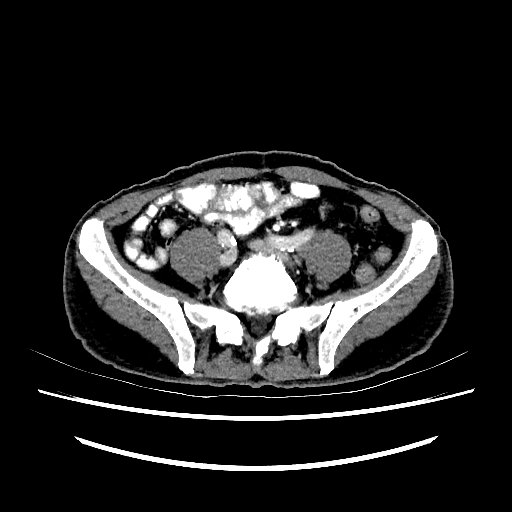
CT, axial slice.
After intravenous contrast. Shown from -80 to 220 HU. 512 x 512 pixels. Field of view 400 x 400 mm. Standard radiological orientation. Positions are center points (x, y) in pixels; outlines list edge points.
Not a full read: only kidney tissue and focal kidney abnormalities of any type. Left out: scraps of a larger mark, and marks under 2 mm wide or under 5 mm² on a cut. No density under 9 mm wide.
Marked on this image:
The slice lies below the level of the kidneys, by roughly 6 cm; no kidney tissue is cut.